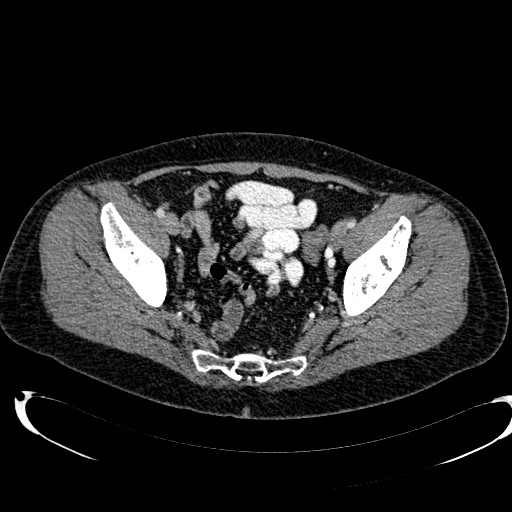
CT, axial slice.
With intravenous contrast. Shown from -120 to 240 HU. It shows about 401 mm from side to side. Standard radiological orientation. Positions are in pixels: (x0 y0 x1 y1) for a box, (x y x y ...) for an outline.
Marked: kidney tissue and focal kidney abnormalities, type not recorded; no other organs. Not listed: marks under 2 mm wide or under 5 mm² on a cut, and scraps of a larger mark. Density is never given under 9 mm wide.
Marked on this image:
No kidney is on this slice, which lies about 9 cm below the level of the kidneys.